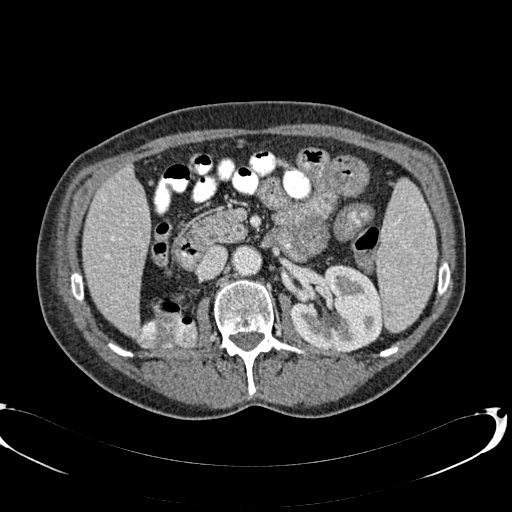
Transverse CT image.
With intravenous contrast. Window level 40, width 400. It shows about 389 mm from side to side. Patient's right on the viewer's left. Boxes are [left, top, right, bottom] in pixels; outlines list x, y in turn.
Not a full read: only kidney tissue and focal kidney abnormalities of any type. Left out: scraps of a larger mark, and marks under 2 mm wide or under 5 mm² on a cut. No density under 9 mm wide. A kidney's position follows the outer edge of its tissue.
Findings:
The right kidney is absent. Left kidney [290, 264, 384, 355], at the level of its middle third.